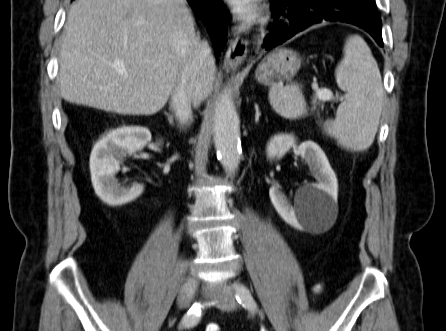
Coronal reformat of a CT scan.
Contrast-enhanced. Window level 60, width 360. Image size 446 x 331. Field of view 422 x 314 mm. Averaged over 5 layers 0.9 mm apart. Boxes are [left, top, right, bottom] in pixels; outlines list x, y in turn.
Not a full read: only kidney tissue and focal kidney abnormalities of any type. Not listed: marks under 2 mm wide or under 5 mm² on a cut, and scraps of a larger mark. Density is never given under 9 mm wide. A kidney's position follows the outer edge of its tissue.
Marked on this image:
The right renal parenchyma is at [88, 124, 153, 207]. Left kidney tissue: in three parts, outline [278, 134, 292, 135, 296, 142, 296, 147, 292, 148, 280, 159, 277, 158, 271, 159, 268, 157, 267, 154, 268, 143, 275, 135], outline [272, 185, 276, 185, 281, 190, 287, 200, 290, 203, 294, 204, 294, 214, 301, 226, 302, 231, 288, 224, 273, 207, 269, 194, 270, 187] and outline [303, 141, 314, 141, 317, 144, 319, 144, 326, 155, 331, 168, 337, 176, 338, 202, 334, 200, 332, 196, 324, 190, 321, 190, 312, 185, 316, 181, 314, 173, 310, 169, 308, 164, 302, 159, 299, 153, 299, 145].
[{"finding": "lesion", "kidney": "left", "site": "lateral lower third", "size": "4.9 x 4.1 cm", "density": "mean about 10 HU, close to water in density", "location": "outline [305, 185, 313, 185, 322, 190, 325, 190, 334, 197, 338, 205, 338, 215, 334, 225, 323, 234, 308, 234, 301, 228, 294, 215, 295, 193, 299, 187]"}]
No focal abnormality is marked in the right kidney on this image.